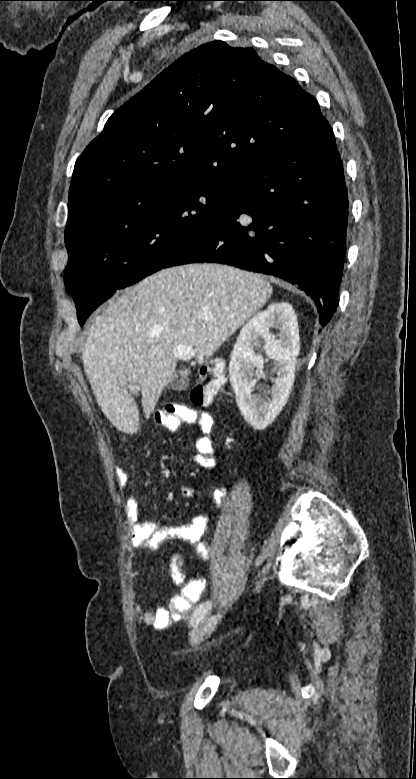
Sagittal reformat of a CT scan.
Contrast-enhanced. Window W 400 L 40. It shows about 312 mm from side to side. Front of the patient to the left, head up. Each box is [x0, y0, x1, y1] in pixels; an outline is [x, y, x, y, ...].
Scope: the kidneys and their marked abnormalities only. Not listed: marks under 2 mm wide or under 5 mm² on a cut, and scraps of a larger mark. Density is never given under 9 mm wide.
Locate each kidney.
The right renal parenchyma is at [227, 301, 302, 431].
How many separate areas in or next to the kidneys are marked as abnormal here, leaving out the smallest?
None.
No lesion is recorded in the right kidney on this cut.